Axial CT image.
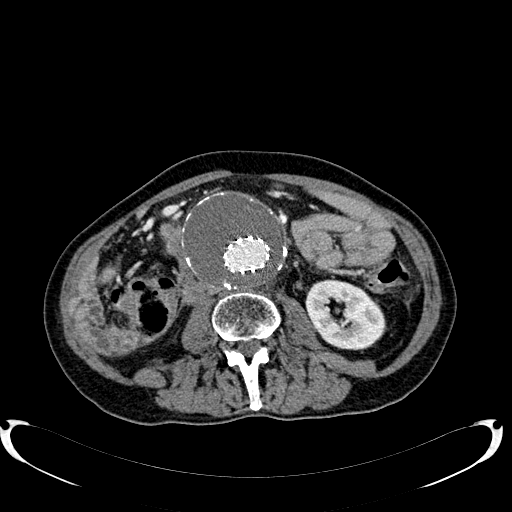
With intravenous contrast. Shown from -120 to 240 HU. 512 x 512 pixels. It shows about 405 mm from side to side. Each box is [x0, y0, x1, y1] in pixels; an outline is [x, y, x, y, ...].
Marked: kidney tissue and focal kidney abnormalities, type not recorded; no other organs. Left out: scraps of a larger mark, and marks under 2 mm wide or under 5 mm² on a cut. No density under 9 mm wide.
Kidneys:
The right kidney is absent. Left kidney tissue: outline [324, 281, 344, 282, 349, 283, 352, 286, 358, 287, 367, 293, 372, 298, 372, 300, 377, 303, 381, 308, 384, 318, 386, 319, 386, 329, 384, 330, 381, 338, 376, 341, 373, 345, 365, 349, 344, 349, 331, 345, 322, 338, 320, 333, 317, 331, 314, 323, 312, 322, 310, 316, 308, 315, 306, 300, 308, 292, 310, 291, 312, 286, 316, 283].
No focal abnormality is marked in the left kidney on this image.